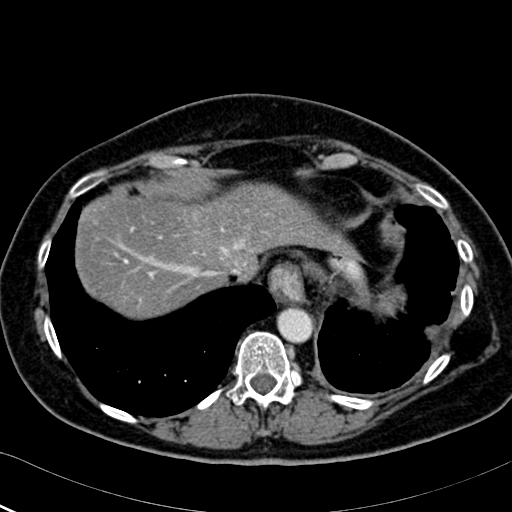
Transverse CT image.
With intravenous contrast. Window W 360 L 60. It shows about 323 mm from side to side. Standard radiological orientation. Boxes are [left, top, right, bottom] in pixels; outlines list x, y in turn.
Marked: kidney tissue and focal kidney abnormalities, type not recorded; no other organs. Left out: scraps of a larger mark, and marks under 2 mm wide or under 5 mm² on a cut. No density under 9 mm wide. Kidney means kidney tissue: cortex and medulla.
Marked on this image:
This slice is roughly 5 cm above the level of the kidneys and shows no kidney.